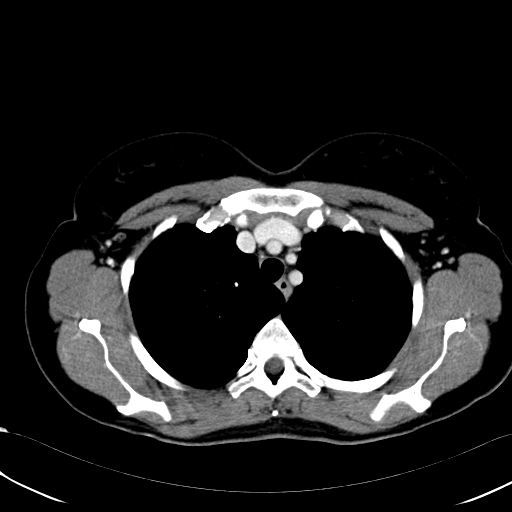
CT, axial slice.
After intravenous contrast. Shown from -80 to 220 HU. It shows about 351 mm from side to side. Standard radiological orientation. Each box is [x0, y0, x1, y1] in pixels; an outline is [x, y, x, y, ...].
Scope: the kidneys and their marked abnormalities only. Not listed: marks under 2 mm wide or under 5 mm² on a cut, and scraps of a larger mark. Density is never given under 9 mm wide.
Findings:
The slice lies above the level of the kidneys, by roughly 18 cm; no kidney tissue is cut.